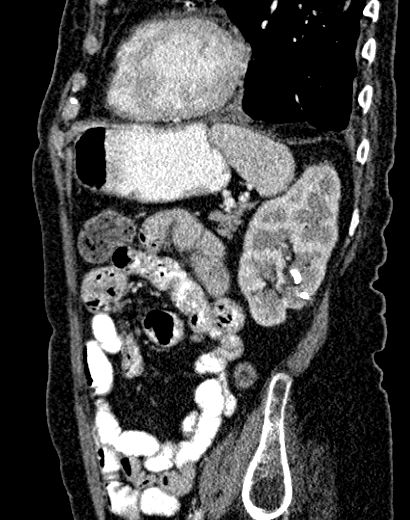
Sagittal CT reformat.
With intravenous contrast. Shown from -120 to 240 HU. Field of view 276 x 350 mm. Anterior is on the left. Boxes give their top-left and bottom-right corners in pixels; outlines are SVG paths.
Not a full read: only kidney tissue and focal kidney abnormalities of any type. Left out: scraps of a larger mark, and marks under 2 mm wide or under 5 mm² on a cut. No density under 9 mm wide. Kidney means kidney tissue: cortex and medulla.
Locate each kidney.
Left kidney tissue: outline M313 165H327L333 168L340 181V204L338 206L337 223L338 240L331 251V255L327 263L324 278L313 298L299 310L287 309L285 311V318L280 325L265 327L257 323L252 316L249 310L248 303L238 283V269L240 266V258L243 252V244L245 241L246 231L252 218L261 205L266 202L282 197L290 188L294 186L301 178L303 173Z.
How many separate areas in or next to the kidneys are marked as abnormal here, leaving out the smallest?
None to list on this cut.